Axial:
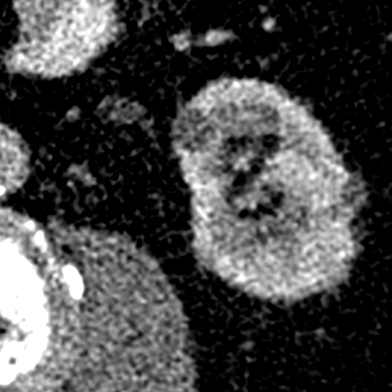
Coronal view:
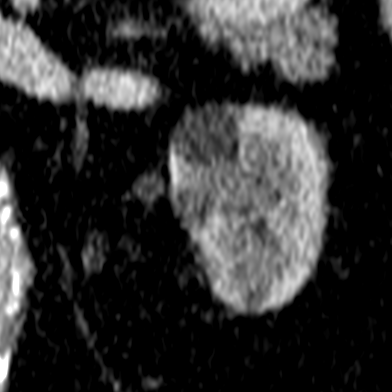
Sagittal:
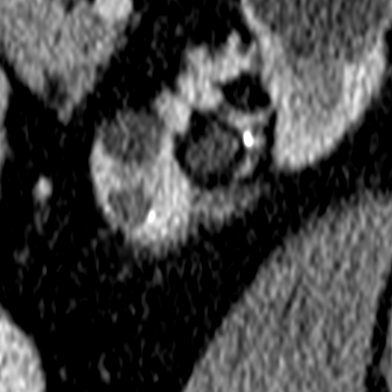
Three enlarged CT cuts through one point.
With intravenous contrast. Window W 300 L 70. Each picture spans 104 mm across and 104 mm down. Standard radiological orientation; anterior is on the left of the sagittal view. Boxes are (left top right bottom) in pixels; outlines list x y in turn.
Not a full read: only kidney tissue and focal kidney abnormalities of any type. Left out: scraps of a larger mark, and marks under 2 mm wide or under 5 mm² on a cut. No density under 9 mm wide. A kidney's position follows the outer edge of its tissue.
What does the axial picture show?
Left kidney tissue: outline (216 79 256 79 259 82 270 82 273 87 291 94 296 102 303 103 310 113 318 118 322 128 330 133 330 138 339 151 339 156 348 163 348 168 355 173 355 178 350 179 345 184 345 198 352 205 359 206 357 242 360 249 357 259 341 271 338 276 320 283 317 291 312 291 306 297 300 297 296 303 266 303 263 297 254 297 251 294 245 294 231 288 225 280 219 279 211 268 201 264 200 258 195 253 194 196 189 193 183 176 182 163 177 161 173 149 168 143 168 135 174 134 177 145 187 152 202 149 215 136 215 128 209 116 197 108 186 108 186 103 196 99 197 95).
12 x 11 mm focal lesion of the left kidney, anteromedial part, at (172 106 217 154); about 30 HU inside, darker than the nearby kidney tissue (about 85 HU). Left renal focal lesion, at (261 104 281 125); only its edge is cut here. Left renal focal lesion, at (317 275 341 296); only its edge is cut here. Left renal focal lesion, at (325 204 343 222); smaller than 5 mm in this plane. Focal lesion of the left kidney, lateral part, 7 x 7 mm, at (343 177 370 208).
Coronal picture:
Left kidney tissue: outline (232 105 285 108 303 117 310 124 322 146 327 169 327 192 318 261 307 284 288 305 270 314 256 313 256 308 260 307 266 298 269 290 266 286 258 286 249 292 246 300 247 304 253 308 253 314 250 315 237 313 229 308 221 297 215 295 191 231 203 225 214 204 212 194 204 189 171 190 170 160 172 153 190 166 233 166 237 163 239 155 238 134 243 119 233 114).
The left kidney has a focal lesion of 20 x 18 mm, medial part, at (170 102 245 168). The left kidney has a focal lesion of 12 x 11 mm, medial part, at (172 187 216 231). Left renal focal lesion, at (244 284 272 310); seen only at its margin on this cut.
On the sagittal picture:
Left kidney tissue: in two parts, outline (163 150 167 150 172 156 188 190 188 197 195 201 195 211 190 222 181 228 173 241 166 242 160 247 151 247 145 242 136 241 130 234 130 230 137 228 146 220 147 214 152 208 147 192 142 189 113 189 108 194 108 209 103 210 99 203 93 177 92 156 93 152 98 151 121 166 150 166 158 159) and outline (251 14 255 14 260 22 282 41 309 48 314 57 323 63 337 63 353 53 364 52 371 38 381 29 386 29 386 65 382 80 371 98 350 128 330 150 303 165 289 163 280 153 276 116 263 80 259 51 248 17).
Focal lesion of the left kidney, anterior part, 18 x 15 mm, at (96 113 166 169). The left kidney has a focal lesion of 12 x 11 mm, lower pole, at (106 187 154 231). Focal lesion of the left kidney, at (246 0 391 65); cut off by the picture's edge.
The focal lesion at (172 106 217 154) (axial), (172 187 216 231) (coronal) and (106 187 154 231) (sagittal) is one and the same: left kidney, anteromedial lower pole, transverse 11 mm, AP 12 mm, craniocaudal 11 mm.